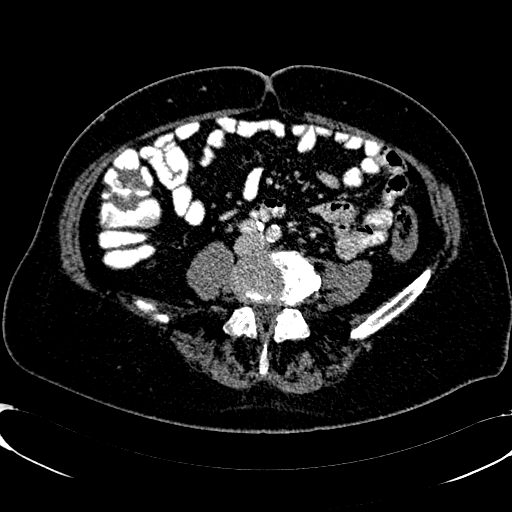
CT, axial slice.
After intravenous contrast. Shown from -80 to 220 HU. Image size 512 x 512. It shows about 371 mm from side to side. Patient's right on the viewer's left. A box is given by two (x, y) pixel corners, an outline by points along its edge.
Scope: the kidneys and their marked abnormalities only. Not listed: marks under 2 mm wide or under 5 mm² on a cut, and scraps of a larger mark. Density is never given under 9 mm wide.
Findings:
No kidney is on this slice, which lies less than 3 cm below the level of the kidneys.